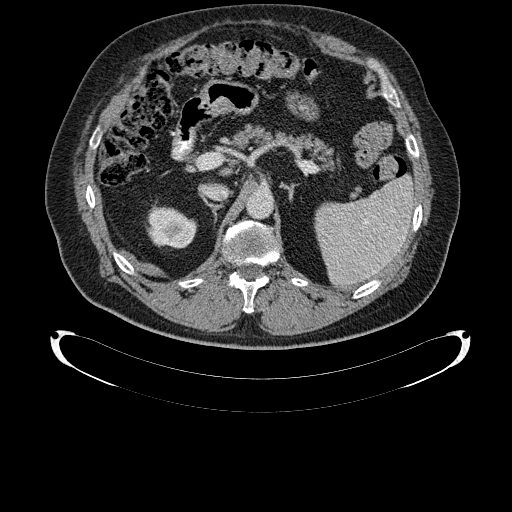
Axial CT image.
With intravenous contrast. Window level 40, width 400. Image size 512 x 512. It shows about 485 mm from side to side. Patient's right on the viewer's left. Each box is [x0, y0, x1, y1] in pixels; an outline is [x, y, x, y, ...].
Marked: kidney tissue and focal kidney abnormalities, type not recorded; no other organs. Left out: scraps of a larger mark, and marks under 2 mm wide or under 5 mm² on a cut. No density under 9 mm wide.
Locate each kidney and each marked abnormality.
Right kidney tissue: [146, 206, 198, 250]; the slice crosses its upper pole. The left kidney ends at about this level.
No focal abnormality is marked in the right kidney on this image.